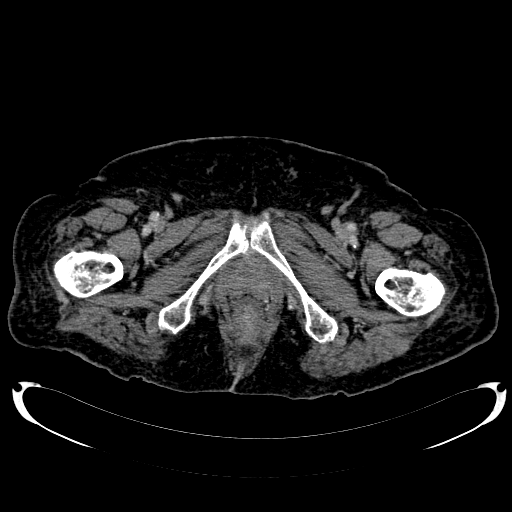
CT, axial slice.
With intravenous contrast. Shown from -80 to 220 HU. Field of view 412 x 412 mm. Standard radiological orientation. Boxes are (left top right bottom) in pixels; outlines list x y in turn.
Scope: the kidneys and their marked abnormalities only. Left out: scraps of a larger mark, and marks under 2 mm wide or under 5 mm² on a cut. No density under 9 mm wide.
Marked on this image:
This slice is roughly 20 cm below the level of the kidneys and shows no kidney.